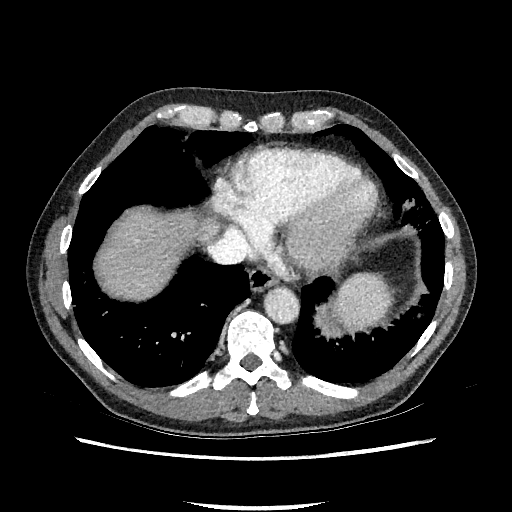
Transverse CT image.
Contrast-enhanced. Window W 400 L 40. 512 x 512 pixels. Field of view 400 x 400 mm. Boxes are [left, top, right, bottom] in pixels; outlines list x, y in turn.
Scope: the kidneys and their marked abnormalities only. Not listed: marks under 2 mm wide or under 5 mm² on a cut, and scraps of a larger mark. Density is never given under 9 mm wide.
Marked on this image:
No kidney is on this slice, which lies roughly 6 cm above the level of the kidneys.